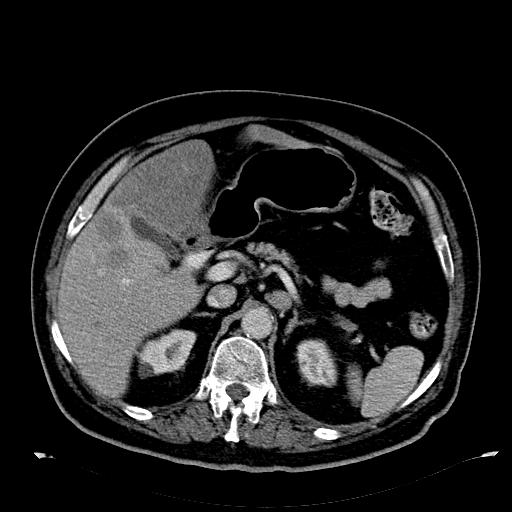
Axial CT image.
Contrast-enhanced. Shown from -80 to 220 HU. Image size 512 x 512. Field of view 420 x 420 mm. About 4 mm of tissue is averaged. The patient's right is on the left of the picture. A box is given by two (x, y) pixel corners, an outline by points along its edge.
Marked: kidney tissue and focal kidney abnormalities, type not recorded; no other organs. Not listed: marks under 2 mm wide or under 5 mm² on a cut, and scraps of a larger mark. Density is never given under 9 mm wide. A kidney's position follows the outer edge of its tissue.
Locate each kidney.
Right kidney tissue: outline (174, 331) (188, 331) (192, 332) (195, 335) (195, 341) (188, 359) (181, 368) (171, 371) (165, 371) (153, 375) (154, 370) (150, 364) (147, 362) (139, 364) (140, 355) (149, 343) (157, 341), cut through its upper pole. The left renal parenchyma is at (295, 338)-(338, 388); the slice crosses its upper pole.
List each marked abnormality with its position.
15 x 14 mm focal abnormality of the right kidney, posterolateral part, at (136, 361)-(155, 380); attenuation near 10 HU, near water density.
8 x 4 mm focal abnormality of the right kidney, at (164, 349)-(173, 361).
Focal abnormality of the left kidney, medial part, 6 x 3 mm, at (298, 361)-(307, 367).